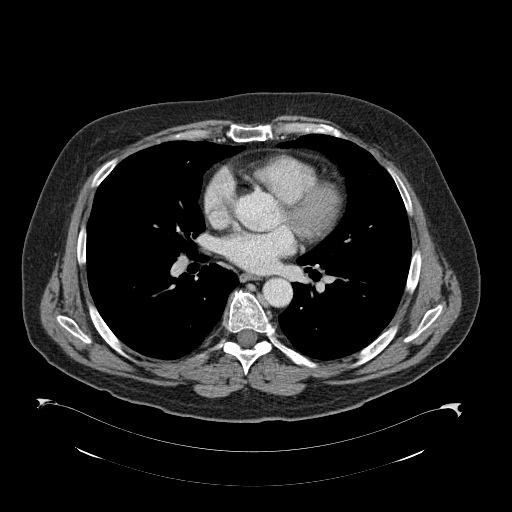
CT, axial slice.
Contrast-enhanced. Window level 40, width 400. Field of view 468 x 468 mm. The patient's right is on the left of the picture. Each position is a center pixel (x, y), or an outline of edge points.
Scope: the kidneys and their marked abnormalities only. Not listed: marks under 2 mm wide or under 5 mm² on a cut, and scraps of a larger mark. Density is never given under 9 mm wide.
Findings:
The slice lies above the level of the kidneys, by roughly 12 cm; no kidney tissue is cut.